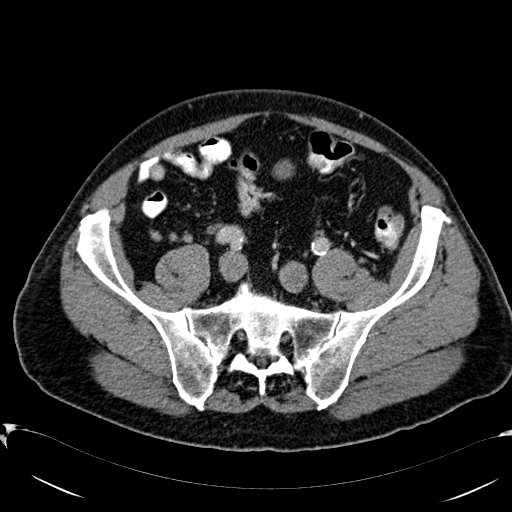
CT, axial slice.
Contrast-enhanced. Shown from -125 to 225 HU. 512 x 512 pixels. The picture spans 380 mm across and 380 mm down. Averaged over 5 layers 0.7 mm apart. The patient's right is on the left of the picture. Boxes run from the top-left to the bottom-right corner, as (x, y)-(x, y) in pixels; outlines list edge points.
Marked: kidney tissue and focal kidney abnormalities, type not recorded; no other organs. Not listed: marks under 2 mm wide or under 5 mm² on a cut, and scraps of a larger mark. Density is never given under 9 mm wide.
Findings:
No kidney is on this slice, which lies roughly 9 cm below the level of the kidney.